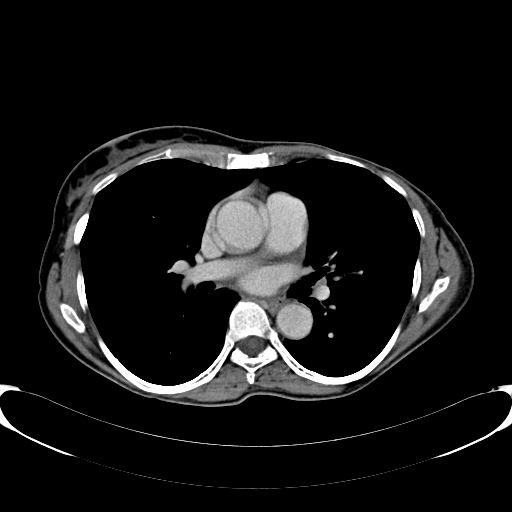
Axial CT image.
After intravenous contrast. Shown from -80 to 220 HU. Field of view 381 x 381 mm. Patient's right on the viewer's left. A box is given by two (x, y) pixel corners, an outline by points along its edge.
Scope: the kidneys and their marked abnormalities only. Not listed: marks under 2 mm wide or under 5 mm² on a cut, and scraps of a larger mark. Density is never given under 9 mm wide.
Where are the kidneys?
The slice lies above the level of the kidneys, by roughly 12 cm; no kidney tissue is cut.
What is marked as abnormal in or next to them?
None.